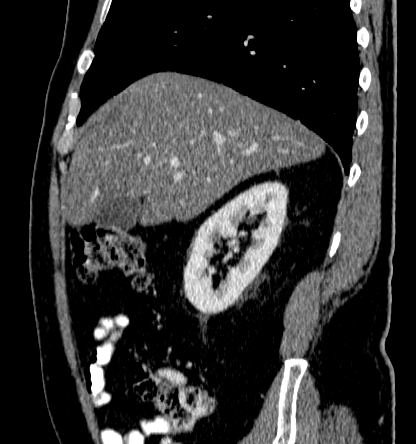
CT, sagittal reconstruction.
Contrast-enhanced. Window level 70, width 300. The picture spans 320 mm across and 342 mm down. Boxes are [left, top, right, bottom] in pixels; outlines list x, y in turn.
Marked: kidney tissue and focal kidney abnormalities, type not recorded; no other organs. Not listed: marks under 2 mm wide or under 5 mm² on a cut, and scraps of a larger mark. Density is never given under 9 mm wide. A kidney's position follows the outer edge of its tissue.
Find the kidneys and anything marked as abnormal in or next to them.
Right kidney tissue: [182, 179, 291, 316].
No focal lesion is recorded in the right kidney on this cut.